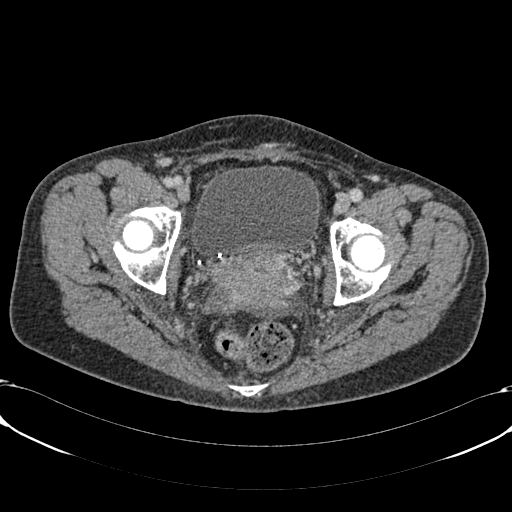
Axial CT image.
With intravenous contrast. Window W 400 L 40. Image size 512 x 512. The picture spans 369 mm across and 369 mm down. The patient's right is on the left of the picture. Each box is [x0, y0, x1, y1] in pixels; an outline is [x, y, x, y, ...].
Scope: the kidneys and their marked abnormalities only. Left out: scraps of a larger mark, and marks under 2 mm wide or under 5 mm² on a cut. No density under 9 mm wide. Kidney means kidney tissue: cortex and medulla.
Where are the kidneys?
The slice lies below the level of the kidneys, by roughly 14 cm; no kidney tissue is cut.
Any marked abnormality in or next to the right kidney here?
No.
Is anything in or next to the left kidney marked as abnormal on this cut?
No.